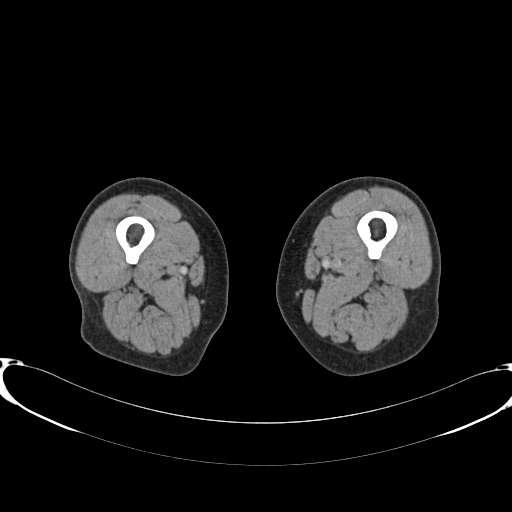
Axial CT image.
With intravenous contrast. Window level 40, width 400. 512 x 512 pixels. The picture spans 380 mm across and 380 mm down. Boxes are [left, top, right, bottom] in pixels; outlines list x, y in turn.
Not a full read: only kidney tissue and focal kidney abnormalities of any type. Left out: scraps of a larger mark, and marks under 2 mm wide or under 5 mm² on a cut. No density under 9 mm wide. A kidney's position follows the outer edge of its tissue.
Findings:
The slice lies below the level of the kidneys, by roughly 38 cm; no kidney tissue is cut.